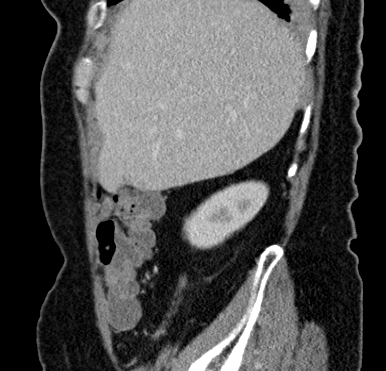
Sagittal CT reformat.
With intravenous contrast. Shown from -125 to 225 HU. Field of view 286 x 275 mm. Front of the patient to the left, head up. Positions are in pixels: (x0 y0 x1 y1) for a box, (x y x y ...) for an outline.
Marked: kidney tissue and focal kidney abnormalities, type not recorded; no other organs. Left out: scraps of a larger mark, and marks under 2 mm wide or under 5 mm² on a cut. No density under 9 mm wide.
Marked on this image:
Right kidney (181 178 270 249).
The right kidney shows no marked focal abnormality here.